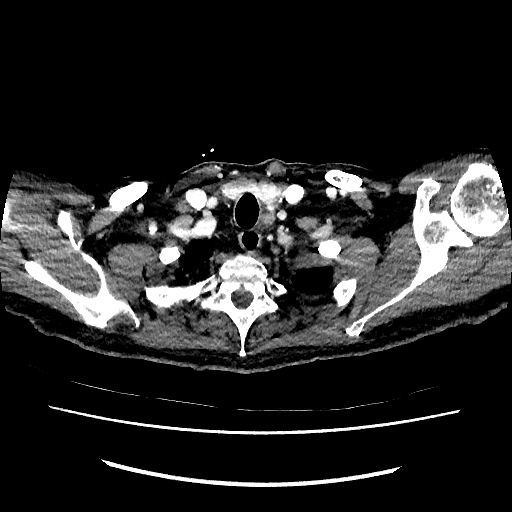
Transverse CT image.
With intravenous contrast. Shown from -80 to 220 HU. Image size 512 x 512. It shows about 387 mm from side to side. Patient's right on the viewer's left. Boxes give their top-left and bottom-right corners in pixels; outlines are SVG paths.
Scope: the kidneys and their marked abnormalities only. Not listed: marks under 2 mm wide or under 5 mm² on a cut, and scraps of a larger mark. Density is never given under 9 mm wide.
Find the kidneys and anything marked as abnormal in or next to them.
This slice is roughly 27 cm above the level of the kidney and shows no kidney.